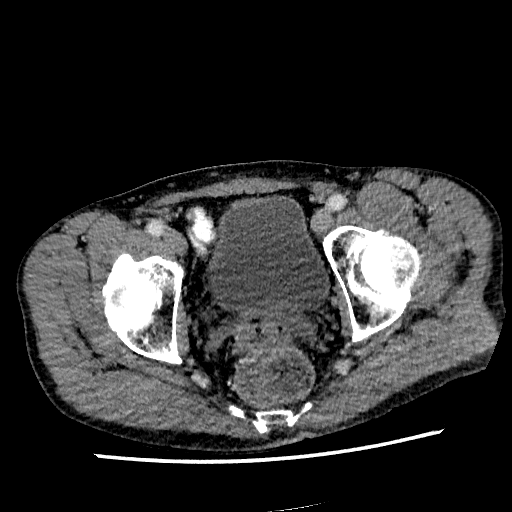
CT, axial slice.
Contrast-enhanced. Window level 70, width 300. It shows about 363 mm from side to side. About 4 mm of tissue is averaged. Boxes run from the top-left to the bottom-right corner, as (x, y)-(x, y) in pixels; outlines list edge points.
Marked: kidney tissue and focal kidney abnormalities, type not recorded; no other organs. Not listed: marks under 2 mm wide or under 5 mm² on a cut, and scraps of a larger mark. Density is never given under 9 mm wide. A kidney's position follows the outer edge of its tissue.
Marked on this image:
This slice is about 13 cm below the level of the kidneys and shows no kidney.